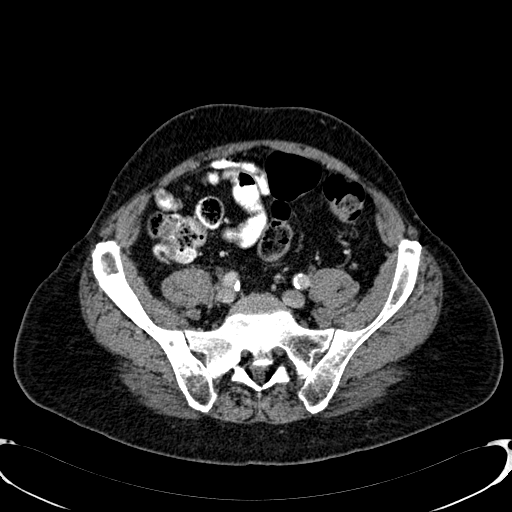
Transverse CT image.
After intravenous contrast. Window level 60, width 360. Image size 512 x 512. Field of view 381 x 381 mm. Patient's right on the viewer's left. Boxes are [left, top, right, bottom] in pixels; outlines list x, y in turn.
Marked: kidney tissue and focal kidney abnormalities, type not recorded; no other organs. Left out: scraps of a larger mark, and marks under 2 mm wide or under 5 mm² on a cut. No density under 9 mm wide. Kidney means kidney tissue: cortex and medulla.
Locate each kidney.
The slice lies below the level of the kidneys, by roughly 8 cm; no kidney tissue is cut.
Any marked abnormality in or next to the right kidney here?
No.
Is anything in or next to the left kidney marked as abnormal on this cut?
No.